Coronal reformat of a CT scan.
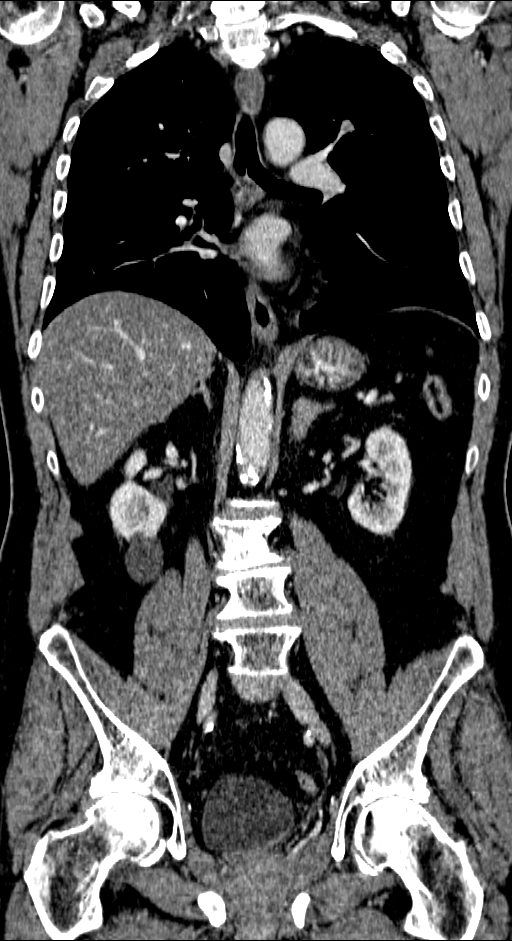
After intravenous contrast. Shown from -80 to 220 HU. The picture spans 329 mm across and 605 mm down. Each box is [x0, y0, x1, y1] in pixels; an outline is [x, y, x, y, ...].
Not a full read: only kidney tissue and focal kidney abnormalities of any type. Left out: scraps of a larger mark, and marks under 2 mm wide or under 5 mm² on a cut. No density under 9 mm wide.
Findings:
Right kidney tissue: in two parts, outline [123, 483, 135, 483, 145, 490, 147, 490, 153, 497, 151, 500, 153, 502, 161, 502, 161, 505, 164, 507, 165, 520, 159, 527, 155, 537, 146, 537, 146, 534, 140, 530, 132, 535, 130, 537, 131, 539, 128, 540, 115, 527, 110, 507, 112, 500] and outline [138, 451, 144, 451, 144, 454, 147, 458, 146, 464, 143, 469, 136, 473, 135, 476, 132, 478, 128, 478, 129, 473, 127, 470, 128, 465, 131, 461, 130, 458, 134, 454, 137, 454]. Left kidney [345, 430, 413, 537].
[{"finding": "abnormality", "kidney": "right", "site": "lower pole", "size": "34 by 25 mm", "density": "about 15 HU inside, hypodense to the adjacent parenchyma (145 HU)", "location": "[124, 529, 164, 582]"}]
No focal abnormality is marked in the left kidney on this image.